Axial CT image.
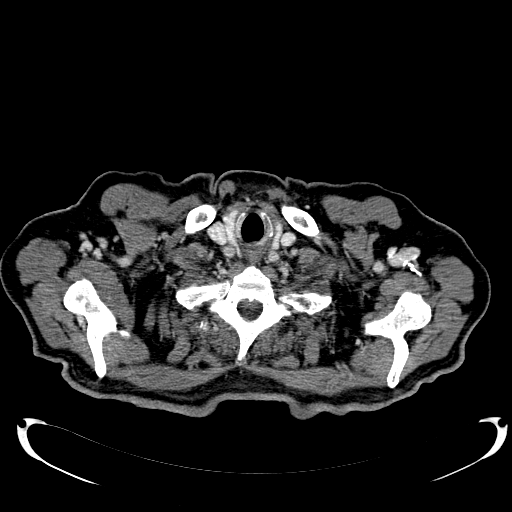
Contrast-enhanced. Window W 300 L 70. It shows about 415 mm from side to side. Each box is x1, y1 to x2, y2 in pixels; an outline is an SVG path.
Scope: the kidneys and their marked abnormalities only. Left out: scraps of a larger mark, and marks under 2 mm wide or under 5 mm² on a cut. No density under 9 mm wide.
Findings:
The slice lies above the level of the kidneys, by roughly 30 cm; no kidney tissue is cut.